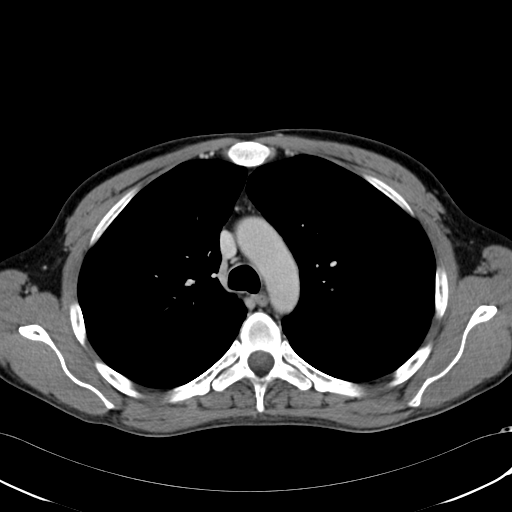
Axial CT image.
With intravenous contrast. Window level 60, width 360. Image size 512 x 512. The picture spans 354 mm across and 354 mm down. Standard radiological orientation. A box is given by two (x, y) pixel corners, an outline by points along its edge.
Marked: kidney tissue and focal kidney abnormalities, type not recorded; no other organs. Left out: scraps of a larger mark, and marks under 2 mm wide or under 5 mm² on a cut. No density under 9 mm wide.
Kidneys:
This slice is about 21 cm above the level of the kidneys and shows no kidney.